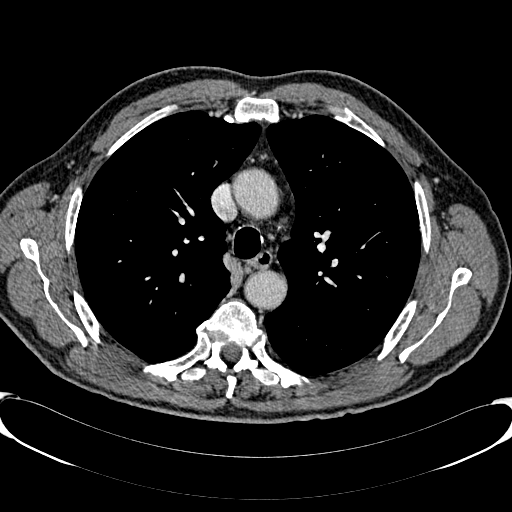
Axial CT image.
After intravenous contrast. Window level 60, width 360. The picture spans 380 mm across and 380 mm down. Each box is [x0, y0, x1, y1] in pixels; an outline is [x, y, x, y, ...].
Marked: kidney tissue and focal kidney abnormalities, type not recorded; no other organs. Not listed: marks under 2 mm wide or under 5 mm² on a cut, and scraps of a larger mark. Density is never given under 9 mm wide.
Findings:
This slice is roughly 19 cm above the level of the kidneys and shows no kidney.